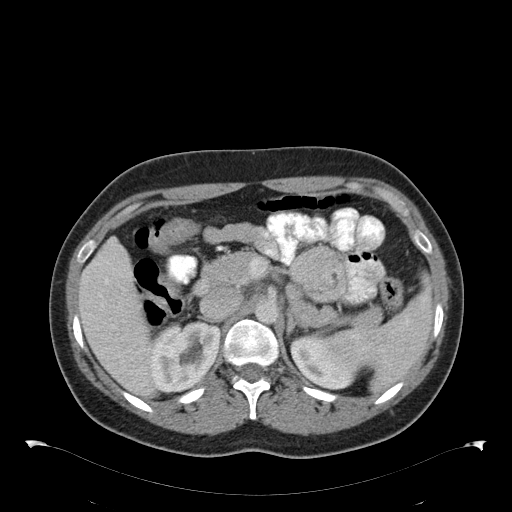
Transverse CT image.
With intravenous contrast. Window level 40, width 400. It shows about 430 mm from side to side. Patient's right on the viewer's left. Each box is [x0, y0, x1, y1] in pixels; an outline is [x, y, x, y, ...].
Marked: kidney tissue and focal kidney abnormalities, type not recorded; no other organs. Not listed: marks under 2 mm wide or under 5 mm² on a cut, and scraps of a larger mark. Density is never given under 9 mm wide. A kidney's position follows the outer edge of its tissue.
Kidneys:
Right kidney tissue: outline [195, 322, 201, 322, 199, 323, 206, 324, 208, 326, 214, 326, 218, 329, 220, 328, 220, 345, 215, 361, 208, 372, 194, 386, 184, 390, 183, 392, 163, 392, 166, 390, 158, 388, 155, 385, 150, 373, 150, 351, 152, 346, 159, 335, 167, 328, 177, 325, 180, 327, 185, 327, 188, 325, 195, 324], at the level of its upper pole. Left kidney tissue: outline [305, 337, 323, 338, 323, 347, 326, 353, 334, 362, 345, 369, 351, 371, 354, 374, 354, 381, 350, 385, 341, 388, 340, 390, 332, 390, 322, 386, 318, 386, 315, 383, 308, 380, 296, 366, 291, 352, 292, 343, 296, 339], at the level of its upper pole.
No focal abnormality is marked in either kidney on this image.